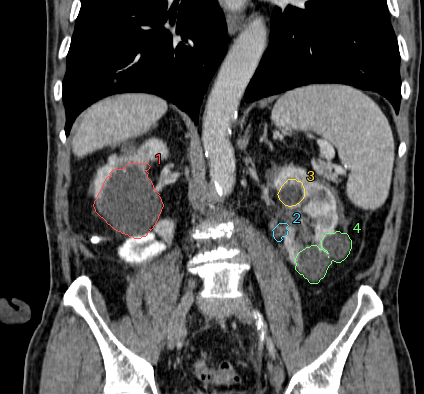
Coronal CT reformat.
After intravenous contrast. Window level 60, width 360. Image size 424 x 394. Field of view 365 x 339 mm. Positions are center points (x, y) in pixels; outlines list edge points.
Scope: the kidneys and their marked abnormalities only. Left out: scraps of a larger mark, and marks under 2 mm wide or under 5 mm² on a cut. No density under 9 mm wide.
Right kidney tissue: outline (150, 139) (160, 139) (163, 141) (168, 148) (167, 155) (161, 160) (151, 160) (146, 166) (128, 166) (125, 171) (115, 171) (112, 174) (113, 177) (109, 178) (106, 182) (105, 187) (99, 196) (98, 200) (95, 200) (95, 198) (92, 197) (95, 192) (94, 188) (92, 186) (90, 188) (90, 183) (93, 183) (99, 168) (109, 160) (122, 153) (136, 151) (140, 146) (143, 145) (145, 141) (148, 141). Left kidney tissue: in two parts, outline (276, 164) (293, 165) (295, 167) (306, 169) (308, 173) (320, 185) (325, 186) (327, 188) (336, 188) (338, 195) (337, 211) (340, 219) (337, 223) (337, 233) (335, 235) (328, 235) (323, 241) (323, 246) (330, 252) (330, 257) (335, 260) (333, 263) (330, 263) (331, 261) (327, 259) (325, 253) (322, 251) (318, 251) (318, 249) (314, 247) (315, 242) (317, 242) (319, 239) (314, 232) (314, 228) (312, 226) (309, 226) (315, 224) (319, 220) (319, 219) (313, 218) (310, 220) (308, 218) (305, 209) (305, 204) (295, 206) (303, 195) (303, 190) (301, 185) (294, 181) (289, 181) (284, 186) (279, 195) (276, 193) (271, 193) (271, 177) (268, 169) and outline (288, 226) (297, 230) (298, 238) (299, 241) (301, 242) (300, 246) (301, 247) (305, 247) (310, 245) (312, 246) (300, 254) (296, 260) (298, 263) (297, 268) (287, 258) (290, 256) (290, 255) (285, 246) (284, 235) (286, 234) (285, 228).
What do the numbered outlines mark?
1. Lesion of the right kidney, 6.3 x 5.7 cm, about 15 HU inside, close to water in density.
2. The left kidney has a lesion of 1.5 x 1.0 cm, medial part, average density 25 HU, hypodense to the adjacent parenchyma (95 HU).
3. The left kidney has a lesion of 2.2 x 1.9 cm, medial part, average density 5 HU, hypodense to the adjacent parenchyma (100 HU).
4. 5.2 x 2.9 cm lesion of the left kidney, lateral lower pole, attenuation near 15 HU, near water density, darker than the nearby kidney tissue (about 100 HU).
Marked but not outlined on the picture:
Lesion of the right kidney, at center (91, 193); seen only at its margin on this cut.
The left kidney has a lesion of 0.8 x 0.6 cm, at center (283, 247).
Left renal lesion, at center (321, 198); seen only at its margin on this cut.